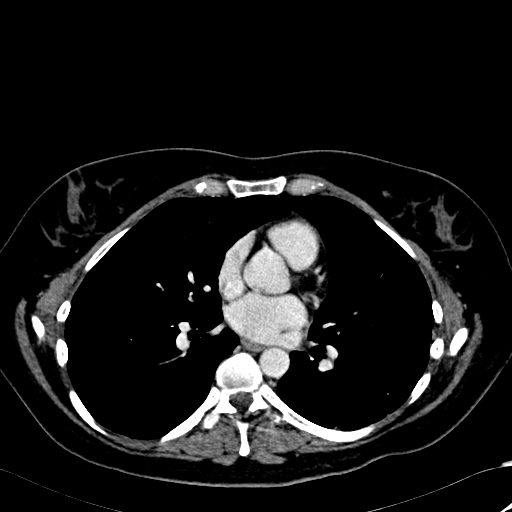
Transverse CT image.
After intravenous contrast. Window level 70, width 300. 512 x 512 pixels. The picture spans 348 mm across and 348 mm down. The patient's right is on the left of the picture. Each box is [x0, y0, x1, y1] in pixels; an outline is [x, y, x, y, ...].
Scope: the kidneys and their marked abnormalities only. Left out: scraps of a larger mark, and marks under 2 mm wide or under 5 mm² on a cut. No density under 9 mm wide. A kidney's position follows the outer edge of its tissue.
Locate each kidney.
The slice lies above the level of the kidneys, by roughly 12 cm; no kidney tissue is cut.
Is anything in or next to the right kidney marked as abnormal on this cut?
No.
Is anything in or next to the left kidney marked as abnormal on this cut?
No.